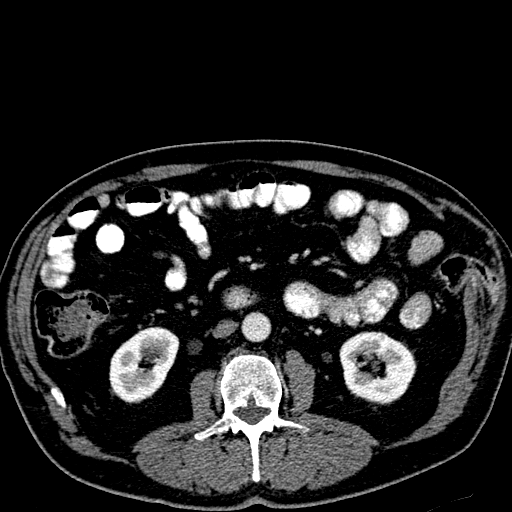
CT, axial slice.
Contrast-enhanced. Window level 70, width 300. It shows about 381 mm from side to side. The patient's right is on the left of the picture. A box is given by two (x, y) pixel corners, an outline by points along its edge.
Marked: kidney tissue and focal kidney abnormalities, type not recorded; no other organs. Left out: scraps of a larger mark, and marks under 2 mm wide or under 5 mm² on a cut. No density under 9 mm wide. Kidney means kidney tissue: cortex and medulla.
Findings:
Right kidney tissue: (108, 325)-(181, 404), at the level of its lower third. The left renal parenchyma is at (338, 330)-(419, 405), cut through its lower third.
| Finding and side | Description | Size on this cut | Attenuation | Position |
|---|---|---|---|---|
| abnormality, left kidney | anterior part | 5 by 5 mm | - | (378, 333)-(386, 342) |
No focal abnormality is marked in the right kidney on this image.